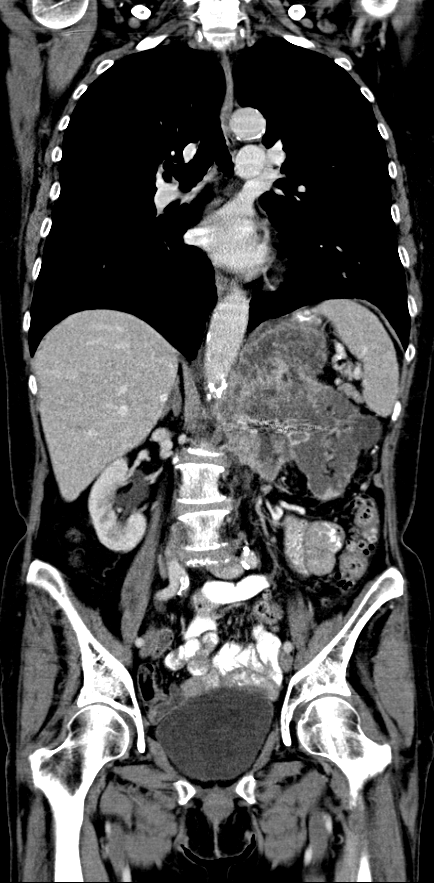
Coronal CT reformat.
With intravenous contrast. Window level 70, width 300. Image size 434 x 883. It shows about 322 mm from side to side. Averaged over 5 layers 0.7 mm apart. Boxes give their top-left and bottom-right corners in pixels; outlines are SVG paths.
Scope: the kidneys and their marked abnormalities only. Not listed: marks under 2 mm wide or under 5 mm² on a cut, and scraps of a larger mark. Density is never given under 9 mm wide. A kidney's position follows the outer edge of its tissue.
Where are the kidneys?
Right kidney x1=87 y1=456 x2=148 y2=553. There is no left kidney.
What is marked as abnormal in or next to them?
The right kidney shows no marked focal lesion here.